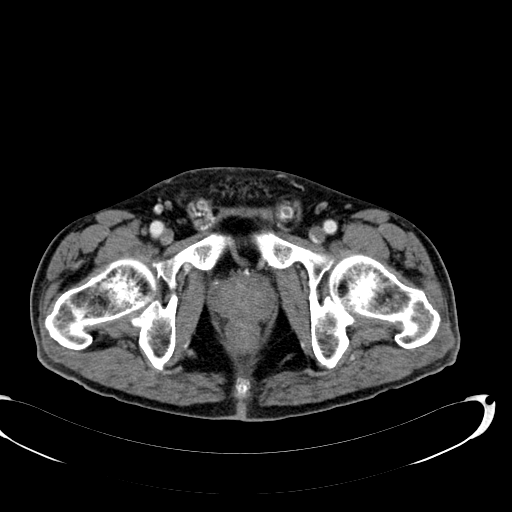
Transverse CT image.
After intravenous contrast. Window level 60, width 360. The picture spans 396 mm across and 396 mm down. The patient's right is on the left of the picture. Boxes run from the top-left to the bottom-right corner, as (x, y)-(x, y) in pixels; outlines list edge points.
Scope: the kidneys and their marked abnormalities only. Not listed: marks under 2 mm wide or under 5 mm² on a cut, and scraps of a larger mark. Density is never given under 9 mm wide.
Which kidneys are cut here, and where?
The slice lies below the level of the kidney, by about 18 cm; no kidney tissue is cut.
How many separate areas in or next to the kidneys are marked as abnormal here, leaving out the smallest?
None.